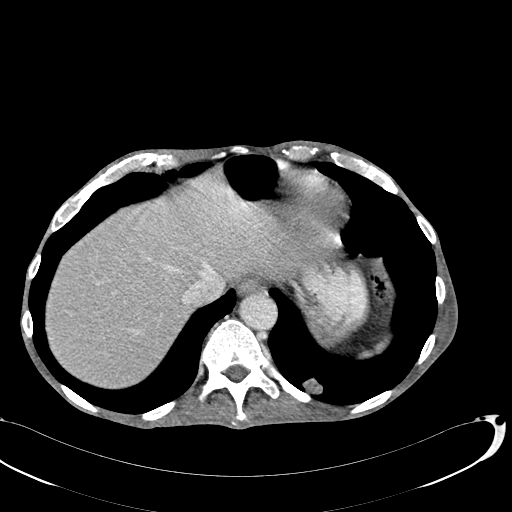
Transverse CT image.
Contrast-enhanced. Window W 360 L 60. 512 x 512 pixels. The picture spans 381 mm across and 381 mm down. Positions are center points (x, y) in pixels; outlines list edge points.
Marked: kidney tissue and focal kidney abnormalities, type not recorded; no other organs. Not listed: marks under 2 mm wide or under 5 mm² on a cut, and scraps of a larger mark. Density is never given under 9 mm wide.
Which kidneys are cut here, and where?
The slice lies above the level of the kidney, by about 9 cm; no kidney tissue is cut.
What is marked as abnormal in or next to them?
None.